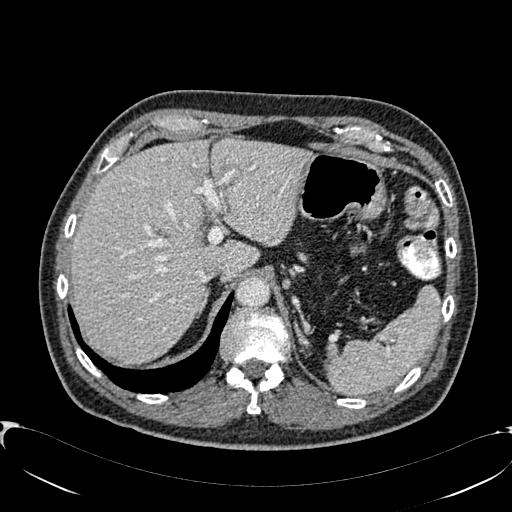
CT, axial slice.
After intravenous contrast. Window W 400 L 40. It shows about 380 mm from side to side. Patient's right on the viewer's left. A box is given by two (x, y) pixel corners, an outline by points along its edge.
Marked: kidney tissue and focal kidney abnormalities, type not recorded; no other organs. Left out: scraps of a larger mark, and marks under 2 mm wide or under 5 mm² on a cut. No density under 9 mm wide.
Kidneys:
This slice is less than 3 cm above the level of the kidney and shows no kidney.